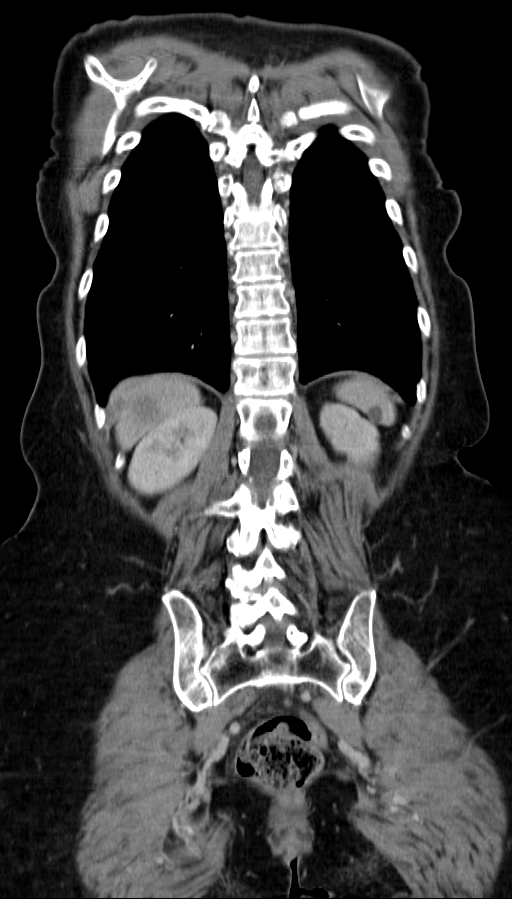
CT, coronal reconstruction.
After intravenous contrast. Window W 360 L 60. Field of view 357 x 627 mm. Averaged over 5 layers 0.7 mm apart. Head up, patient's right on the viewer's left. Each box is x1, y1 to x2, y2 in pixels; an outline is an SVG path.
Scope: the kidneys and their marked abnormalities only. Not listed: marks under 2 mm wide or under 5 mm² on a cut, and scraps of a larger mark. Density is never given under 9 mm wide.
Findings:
Right kidney tissue: outline M195 406L208 407L217 415V422L211 441L198 464L184 479L180 480L178 483L162 492L153 495H146L144 493L138 492L129 481V472L132 457L139 442L153 428L164 420L168 419L174 413L185 409H191Z. Left kidney tissue: outline M331 402H339L348 405L357 411L362 417L370 420L375 424L379 433L380 442V453L376 462H360L355 458H350L334 449L320 424L321 410L326 403Z.
No lesion is recorded in either kidney on this cut.